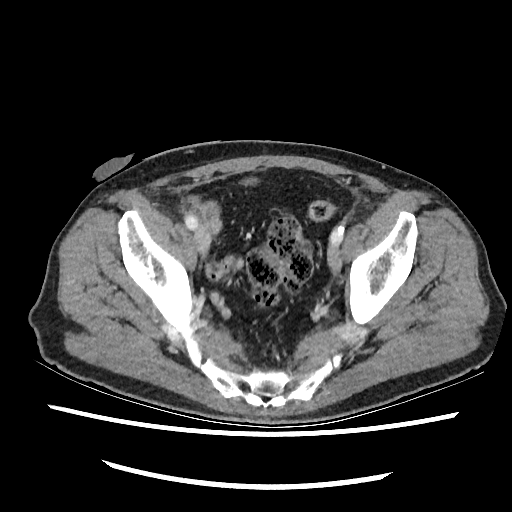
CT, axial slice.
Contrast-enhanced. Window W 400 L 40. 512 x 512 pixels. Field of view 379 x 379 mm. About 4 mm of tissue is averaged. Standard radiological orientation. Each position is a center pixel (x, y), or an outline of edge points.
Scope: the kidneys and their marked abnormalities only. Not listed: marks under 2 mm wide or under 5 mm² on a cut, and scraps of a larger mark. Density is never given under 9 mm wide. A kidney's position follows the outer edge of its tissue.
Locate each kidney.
This slice is roughly 13 cm below the level of the kidneys and shows no kidney.
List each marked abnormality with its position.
None.